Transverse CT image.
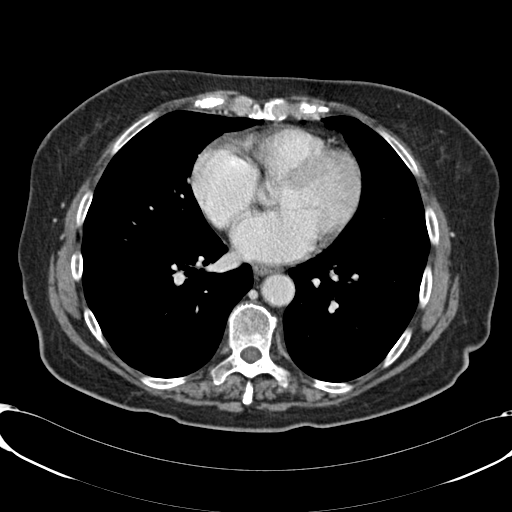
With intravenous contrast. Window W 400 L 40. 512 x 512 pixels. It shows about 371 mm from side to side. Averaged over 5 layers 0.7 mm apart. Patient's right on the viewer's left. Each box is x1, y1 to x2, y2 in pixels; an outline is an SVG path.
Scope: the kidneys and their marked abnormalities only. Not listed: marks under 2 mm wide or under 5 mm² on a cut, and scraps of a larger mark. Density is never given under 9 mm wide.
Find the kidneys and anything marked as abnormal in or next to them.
This slice is roughly 8 cm above the level of the kidneys and shows no kidney.